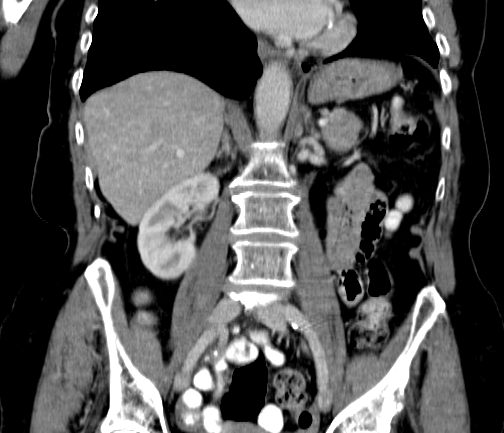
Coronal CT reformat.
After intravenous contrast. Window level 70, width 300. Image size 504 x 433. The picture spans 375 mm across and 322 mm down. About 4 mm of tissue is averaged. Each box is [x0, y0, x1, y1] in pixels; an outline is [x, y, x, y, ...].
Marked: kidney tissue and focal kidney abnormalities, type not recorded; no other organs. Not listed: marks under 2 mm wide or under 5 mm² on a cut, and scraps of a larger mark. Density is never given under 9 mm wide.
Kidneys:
Right kidney tissue: outline [205, 172, 211, 172, 219, 182, 219, 191, 216, 200, 201, 213, 196, 212, 196, 206, 191, 206, 188, 212, 180, 214, 171, 233, 173, 236, 176, 237, 193, 236, 195, 244, 195, 257, 189, 266, 177, 277, 158, 278, 148, 269, 141, 258, 138, 247, 138, 235, 140, 225, 149, 209, 162, 195, 181, 182]. No left kidney on this image.
No focal abnormality is marked in the right kidney on this image.